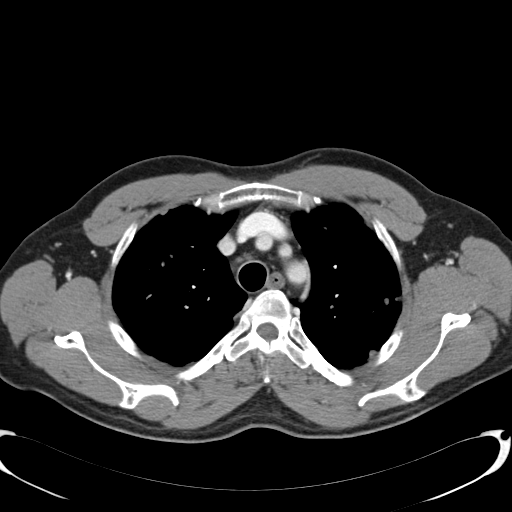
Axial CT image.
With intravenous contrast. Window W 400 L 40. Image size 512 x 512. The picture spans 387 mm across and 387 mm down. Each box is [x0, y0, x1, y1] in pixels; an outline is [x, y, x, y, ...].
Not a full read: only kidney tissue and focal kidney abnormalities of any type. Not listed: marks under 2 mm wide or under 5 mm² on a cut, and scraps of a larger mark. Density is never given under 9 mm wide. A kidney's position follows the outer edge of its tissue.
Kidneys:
The slice lies above the level of the kidney, by about 19 cm; no kidney tissue is cut.